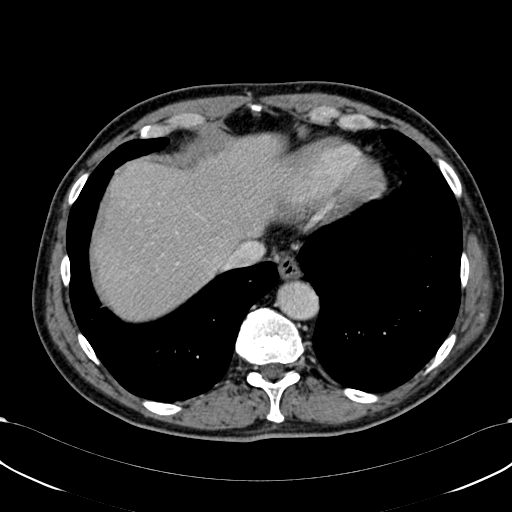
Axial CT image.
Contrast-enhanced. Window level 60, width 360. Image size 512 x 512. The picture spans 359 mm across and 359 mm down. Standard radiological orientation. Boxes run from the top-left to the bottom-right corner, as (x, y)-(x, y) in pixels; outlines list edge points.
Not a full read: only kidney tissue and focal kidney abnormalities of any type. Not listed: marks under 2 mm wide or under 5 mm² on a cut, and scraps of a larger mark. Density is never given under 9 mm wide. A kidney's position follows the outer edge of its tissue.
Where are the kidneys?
This slice is about 7 cm above the level of the kidneys and shows no kidney.
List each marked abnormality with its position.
None.